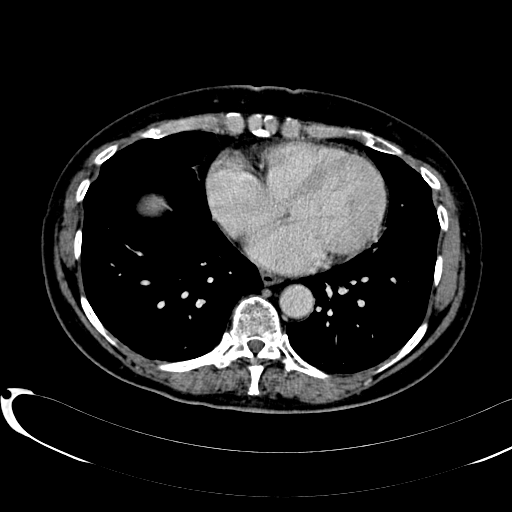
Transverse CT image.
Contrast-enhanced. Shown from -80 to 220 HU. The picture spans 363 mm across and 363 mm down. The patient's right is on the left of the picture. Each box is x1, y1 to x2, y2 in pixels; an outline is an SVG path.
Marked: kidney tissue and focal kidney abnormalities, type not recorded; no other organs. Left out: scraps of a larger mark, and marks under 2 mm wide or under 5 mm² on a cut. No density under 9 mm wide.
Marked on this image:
This slice is about 9 cm above the level of the kidneys and shows no kidney.